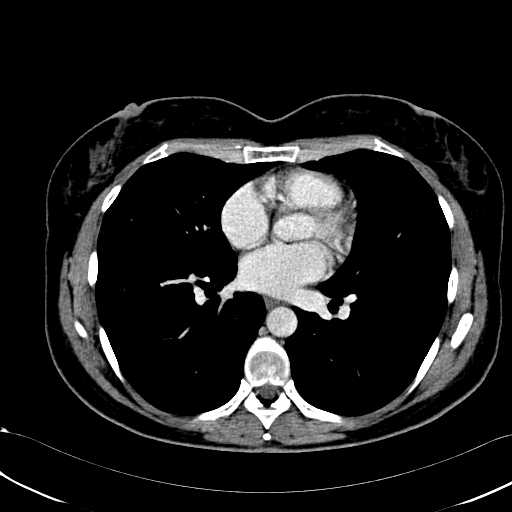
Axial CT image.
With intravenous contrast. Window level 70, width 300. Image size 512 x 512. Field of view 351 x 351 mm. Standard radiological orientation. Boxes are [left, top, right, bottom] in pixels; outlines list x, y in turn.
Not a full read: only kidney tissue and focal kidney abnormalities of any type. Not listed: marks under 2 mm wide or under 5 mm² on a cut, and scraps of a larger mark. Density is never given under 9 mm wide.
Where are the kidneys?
The slice lies above the level of the kidneys, by about 10 cm; no kidney tissue is cut.
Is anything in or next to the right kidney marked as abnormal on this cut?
No.
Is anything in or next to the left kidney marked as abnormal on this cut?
No.